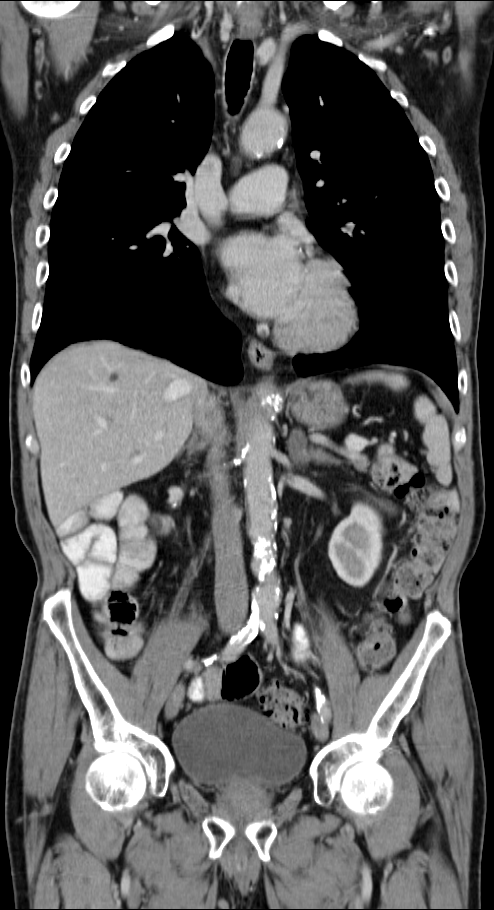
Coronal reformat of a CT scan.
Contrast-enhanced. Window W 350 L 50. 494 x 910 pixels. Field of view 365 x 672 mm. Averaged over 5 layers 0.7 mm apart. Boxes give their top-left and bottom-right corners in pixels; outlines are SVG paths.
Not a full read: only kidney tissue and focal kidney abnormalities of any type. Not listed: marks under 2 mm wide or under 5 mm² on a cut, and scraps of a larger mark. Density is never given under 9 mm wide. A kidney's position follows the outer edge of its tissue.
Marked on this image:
The right renal parenchyma is at x1=159 y1=514 x2=174 y2=533. Left kidney x1=327 y1=501 x2=384 y2=589.
| Finding | Site and notes | Size | Density | Location |
|---|---|---|---|---|
| lesion, right kidney | - | 16 by 11 mm | - | x1=145 y1=512 x2=164 y2=534 |